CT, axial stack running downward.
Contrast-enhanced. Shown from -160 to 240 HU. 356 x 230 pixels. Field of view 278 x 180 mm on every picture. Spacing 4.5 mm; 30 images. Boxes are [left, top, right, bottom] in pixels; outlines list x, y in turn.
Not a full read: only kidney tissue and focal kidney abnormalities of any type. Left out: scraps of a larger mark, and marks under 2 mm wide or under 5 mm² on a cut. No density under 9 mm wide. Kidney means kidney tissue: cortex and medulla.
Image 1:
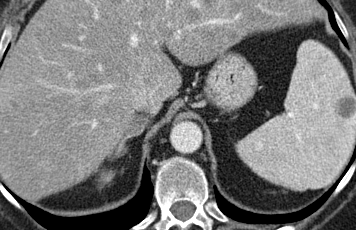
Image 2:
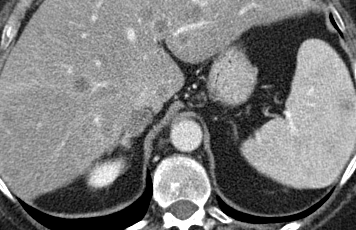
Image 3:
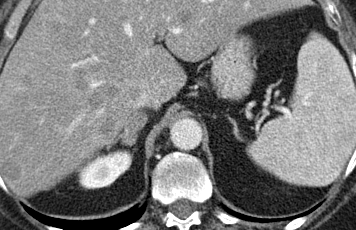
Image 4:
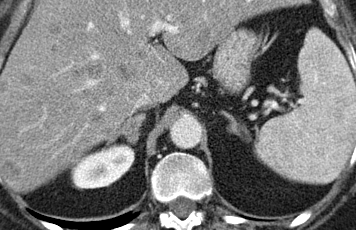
Right kidney: first seen on image 2. No lesion is marked on images 1 to 4.
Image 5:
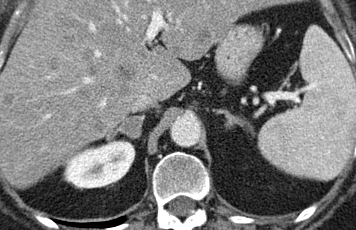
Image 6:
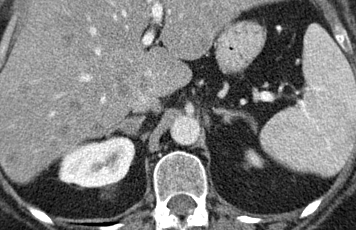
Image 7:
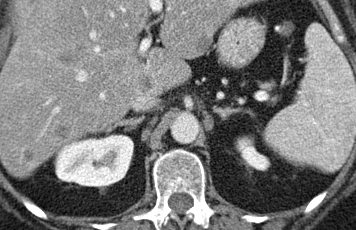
Left kidney: first seen on image 7. On image 5, right kidney [64, 140, 137, 190]. No lesion is marked on images 5 to 7.
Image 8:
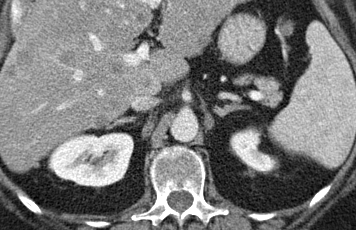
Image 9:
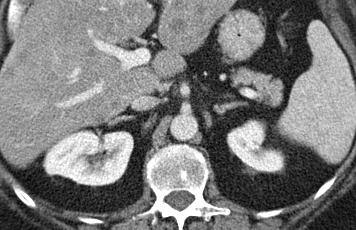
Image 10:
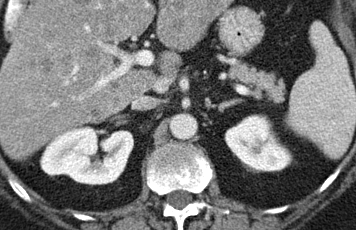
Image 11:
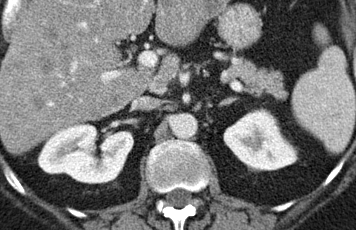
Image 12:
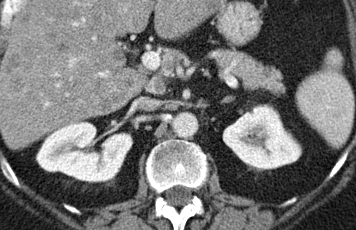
On image 11, right kidney [36, 124, 136, 185] and left kidney [222, 109, 299, 172]. 5 x 4 mm lesion of the left kidney, anterior part, at the junction of the mid portion and upper pole, seen on image 12, [248, 109, 254, 114].
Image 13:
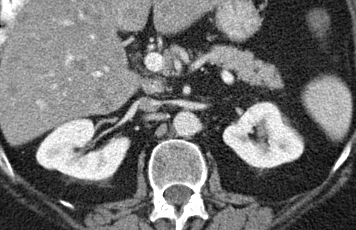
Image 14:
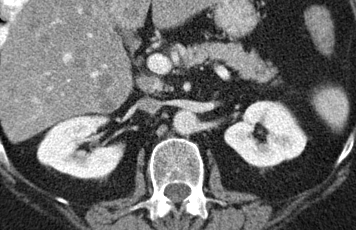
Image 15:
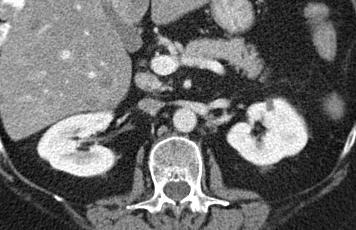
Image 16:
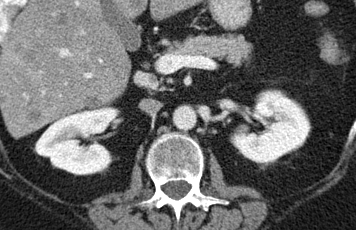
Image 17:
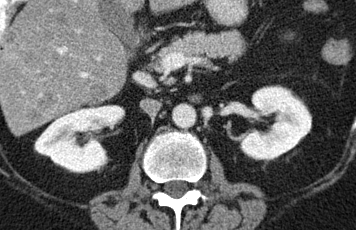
Image 14: right kidney [36, 115, 126, 181] and left kidney [222, 100, 308, 169]. The left kidney has a lesion of 10 x 9 mm, anterior mid portion, on image 15 at [264, 98, 275, 112].
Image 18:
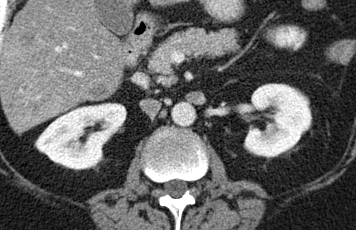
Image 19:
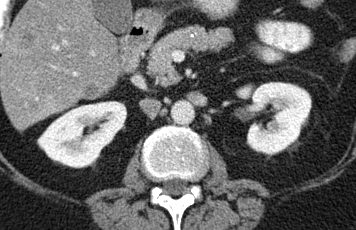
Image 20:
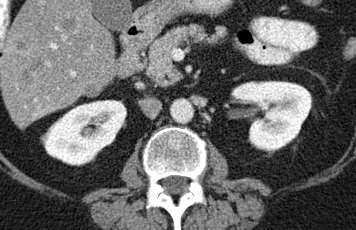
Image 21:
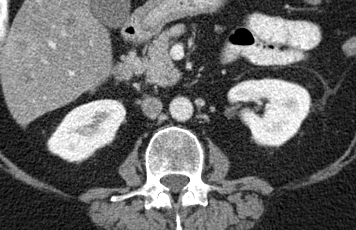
On image 20, right kidney [43, 98, 129, 167] and left kidney [231, 80, 314, 153]. No lesion is marked on images 18 to 21.
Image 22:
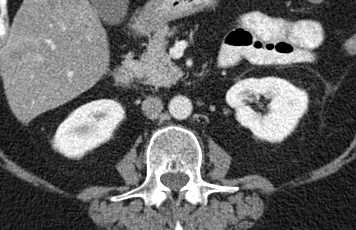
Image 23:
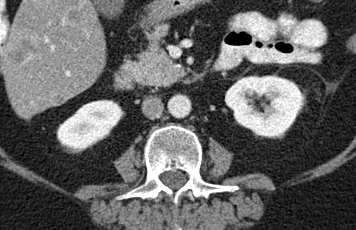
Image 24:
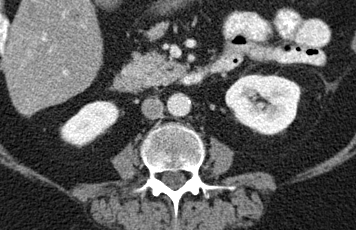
Image 23: right kidney [57, 98, 125, 153] and left kidney [223, 74, 307, 140]. No lesion is marked on images 22 to 24.
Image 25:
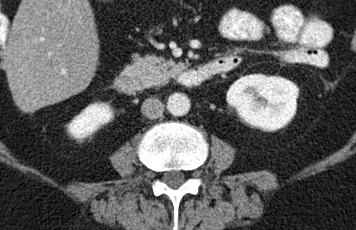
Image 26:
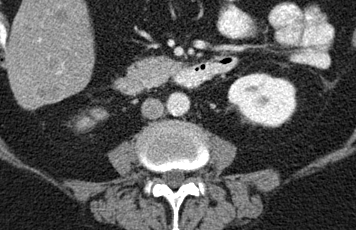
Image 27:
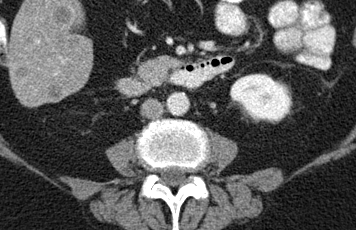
On image 26, left kidney [227, 72, 296, 128]. Images 25 to 27: no lesion recorded. The right kidney ends on image 26.
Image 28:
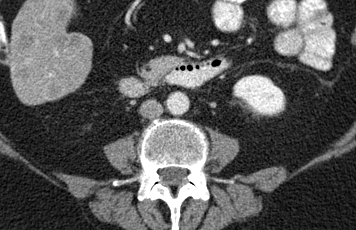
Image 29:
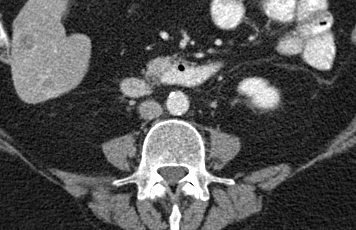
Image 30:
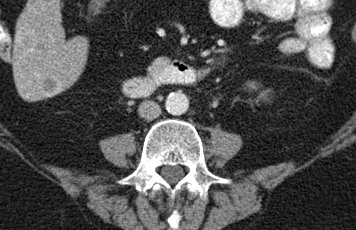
Images 28 to 30: no lesion recorded. Left kidney: last seen on image 29.
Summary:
Right kidney: about 12.5 cm long, about 180 mL of kidney tissue, no marked lesions.
The left kidney measures about 12.5 cm from pole to pole (tissue volume about 160 mL), with two marked lesions.